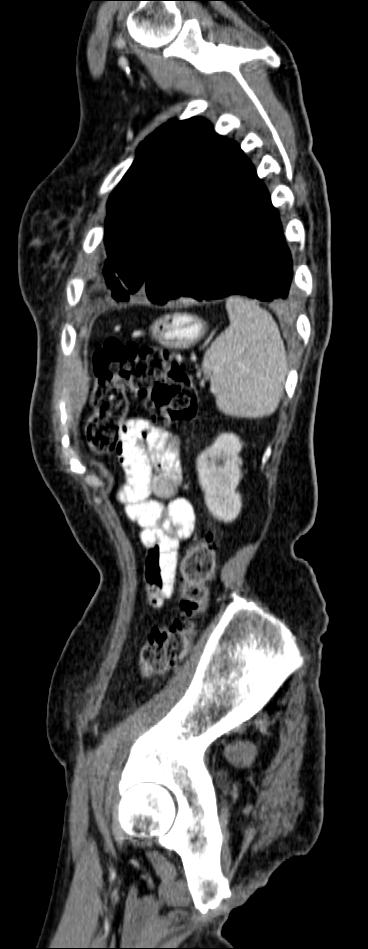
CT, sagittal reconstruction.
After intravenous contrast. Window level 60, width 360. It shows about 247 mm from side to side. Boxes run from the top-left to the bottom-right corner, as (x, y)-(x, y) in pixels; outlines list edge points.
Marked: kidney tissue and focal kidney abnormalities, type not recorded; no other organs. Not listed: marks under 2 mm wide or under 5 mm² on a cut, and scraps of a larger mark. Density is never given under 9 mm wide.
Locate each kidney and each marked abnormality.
Left kidney tissue: (195, 431)-(245, 524).
[{"finding": "focal lesion", "kidney": "left", "notes": "under 5 mm on this cut", "location": "(206, 456)-(212, 461)"},
{"finding": "focal lesion", "kidney": "left", "notes": "under 5 mm on this cut", "location": "(216, 459)-(223, 465)"}]